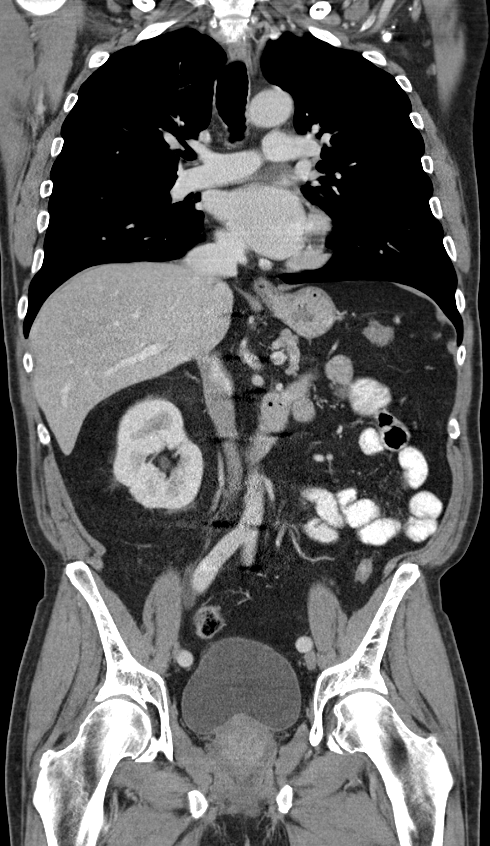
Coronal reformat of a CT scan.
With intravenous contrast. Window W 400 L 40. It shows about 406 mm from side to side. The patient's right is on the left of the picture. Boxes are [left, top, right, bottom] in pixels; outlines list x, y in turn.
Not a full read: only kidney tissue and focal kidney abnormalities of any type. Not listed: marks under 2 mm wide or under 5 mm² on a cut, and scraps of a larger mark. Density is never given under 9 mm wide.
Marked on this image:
Right kidney tissue: outline [151, 398, 163, 398, 172, 405, 177, 407, 183, 423, 184, 432, 188, 435, 187, 437, 196, 445, 202, 455, 203, 469, 201, 482, 198, 490, 192, 501, 178, 511, 167, 511, 160, 508, 145, 507, 137, 500, 123, 481, 121, 479, 118, 479, 114, 473, 117, 435, 122, 420, 125, 414, 130, 409, 138, 403]. No left kidney on this image.
No focal abnormality is recorded in the right kidney on this cut.